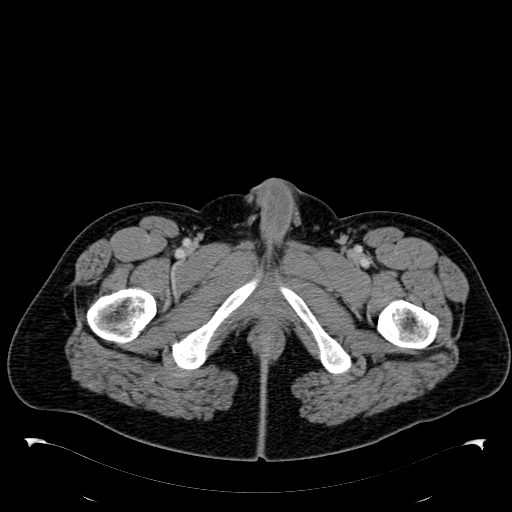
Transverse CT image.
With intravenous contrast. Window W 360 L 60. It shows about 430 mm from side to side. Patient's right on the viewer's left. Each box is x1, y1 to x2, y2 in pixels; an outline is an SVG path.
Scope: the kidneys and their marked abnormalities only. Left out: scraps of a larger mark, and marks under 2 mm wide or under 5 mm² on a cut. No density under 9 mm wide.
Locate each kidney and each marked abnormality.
The slice lies below the level of the kidneys, by about 26 cm; no kidney tissue is cut.